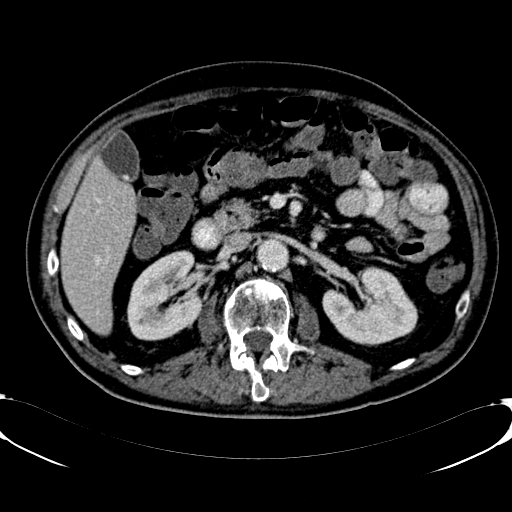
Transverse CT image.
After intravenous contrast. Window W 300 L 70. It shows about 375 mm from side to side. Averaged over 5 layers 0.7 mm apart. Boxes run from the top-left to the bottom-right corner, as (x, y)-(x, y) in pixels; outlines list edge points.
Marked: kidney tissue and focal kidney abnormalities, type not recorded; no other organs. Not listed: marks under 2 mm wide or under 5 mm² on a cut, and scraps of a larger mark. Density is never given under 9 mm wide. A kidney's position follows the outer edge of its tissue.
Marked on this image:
Right kidney tissue: outline (179, 251) (190, 252) (193, 256) (194, 266) (184, 277) (172, 285) (170, 290) (171, 293) (166, 301) (161, 305) (161, 306) (164, 309) (165, 309) (167, 307) (178, 304) (193, 295) (197, 295) (201, 300) (201, 314) (187, 328) (171, 337) (154, 341) (139, 340) (131, 330) (128, 317) (129, 299) (133, 285) (136, 282) (138, 276) (147, 266) (167, 255), cut through its mid portion. Left kidney tissue: outline (365, 269) (381, 269) (387, 271) (398, 280) (406, 295) (414, 304) (417, 310) (417, 323) (409, 333) (383, 344) (356, 343) (344, 337) (337, 330) (334, 324) (327, 316) (323, 308) (323, 296) (325, 292) (328, 290) (338, 291) (347, 297) (359, 312) (367, 312) (369, 310) (370, 298) (362, 280) (362, 273), cut through its mid portion.
Focal lesion of the right kidney, at (138, 317)-(145, 325); under 5 mm on this cut.
The left kidney shows no marked focal lesion here.